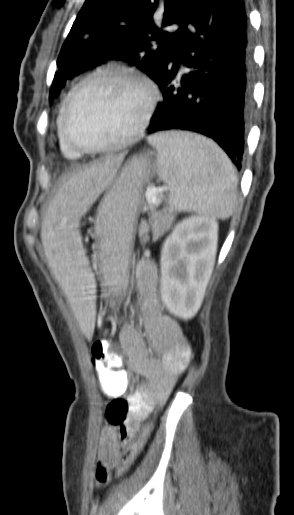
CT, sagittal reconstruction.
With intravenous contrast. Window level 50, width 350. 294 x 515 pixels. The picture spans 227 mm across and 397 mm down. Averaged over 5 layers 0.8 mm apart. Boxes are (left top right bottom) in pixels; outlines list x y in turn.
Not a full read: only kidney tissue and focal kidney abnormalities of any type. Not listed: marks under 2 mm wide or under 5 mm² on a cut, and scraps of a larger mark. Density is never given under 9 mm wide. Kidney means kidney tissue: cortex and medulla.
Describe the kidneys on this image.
Left kidney tissue: outline (196 216 214 218 218 224 219 230 215 261 206 294 196 315 188 319 180 318 174 315 162 303 162 292 159 284 161 276 161 266 159 257 163 249 164 241 170 236 172 231 184 220).
No focal abnormality is recorded in the left kidney on this cut.